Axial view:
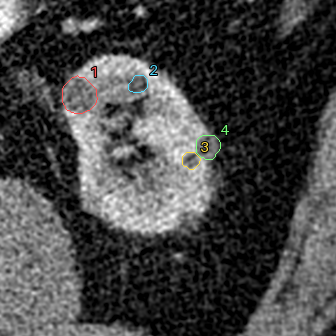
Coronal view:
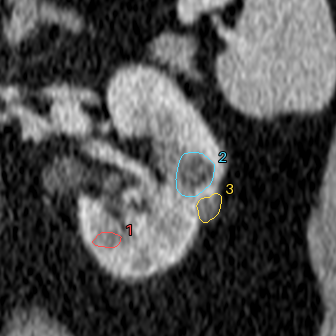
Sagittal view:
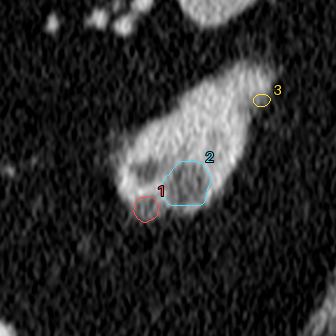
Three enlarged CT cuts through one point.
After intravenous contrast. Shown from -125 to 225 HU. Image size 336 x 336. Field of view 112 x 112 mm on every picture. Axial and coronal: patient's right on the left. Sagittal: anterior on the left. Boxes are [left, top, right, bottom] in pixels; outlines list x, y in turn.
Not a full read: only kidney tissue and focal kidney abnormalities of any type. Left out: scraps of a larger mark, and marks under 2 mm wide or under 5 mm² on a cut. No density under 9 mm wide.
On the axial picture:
Left kidney tissue: outline [97, 56, 125, 56, 127, 58, 136, 58, 155, 67, 162, 74, 166, 74, 181, 93, 188, 98, 189, 104, 200, 117, 211, 136, 203, 137, 198, 141, 198, 153, 201, 156, 213, 159, 214, 190, 207, 200, 202, 212, 192, 208, 180, 210, 174, 217, 174, 228, 165, 235, 137, 237, 107, 226, 106, 223, 95, 214, 94, 208, 81, 193, 81, 142, 74, 130, 73, 124, 64, 115, 62, 104, 65, 104, 68, 109, 75, 112, 82, 112, 89, 109, 94, 104, 96, 99, 95, 90, 84, 79, 79, 79, 75, 77, 75, 74].
1. 12 x 11 mm focal lesion of the left kidney, anteromedial part, about 35 HU inside, darker than the nearby kidney tissue (about 90 HU).
2. Focal lesion of the left kidney, anterior part, 6 x 5 mm.
3. The left kidney has a focal lesion of 5 x 5 mm, lateral part.
4. The left kidney has a focal lesion of 8 x 8 mm, lateral part.
Marked but not outlined on the picture:
Left renal focal lesion, at [172, 206, 204, 235]; only its edge is cut here.
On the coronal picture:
Left kidney tissue: outline [134, 68, 147, 69, 162, 75, 172, 82, 185, 95, 195, 111, 200, 115, 203, 122, 210, 129, 222, 152, 222, 175, 218, 193, 210, 199, 202, 200, 198, 206, 204, 225, 197, 233, 193, 242, 193, 247, 189, 251, 188, 256, 161, 275, 153, 276, 140, 283, 129, 283, 124, 279, 119, 279, 108, 274, 98, 265, 92, 251, 86, 247, 78, 216, 81, 202, 87, 202, 102, 204, 112, 213, 120, 217, 126, 219, 131, 218, 148, 206, 159, 187, 162, 166, 155, 143, 149, 137, 121, 136, 110, 120, 109, 108, 107, 105, 108, 93, 114, 81, 121, 73].
1. The left kidney has a focal lesion of 9 x 5 mm, medial lower third.
2. 14 x 12 mm focal lesion of the left kidney, middle third.
3. The left kidney has a focal lesion of 10 x 7 mm, lateral part.
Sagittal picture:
Left kidney tissue: outline [256, 69, 261, 69, 269, 75, 269, 94, 267, 96, 260, 96, 256, 99, 255, 103, 257, 112, 249, 125, 249, 135, 245, 153, 236, 170, 225, 184, 215, 191, 213, 198, 206, 202, 204, 198, 209, 179, 203, 168, 198, 164, 181, 164, 166, 180, 164, 184, 164, 192, 171, 203, 196, 204, 198, 205, 197, 212, 191, 214, 165, 213, 159, 215, 156, 211, 157, 206, 151, 199, 140, 200, 137, 207, 131, 209, 122, 190, 119, 176, 119, 165, 129, 142, 148, 124, 164, 115, 172, 113, 185, 97, 199, 90, 211, 79, 220, 78, 226, 74, 235, 72, 252, 72].
1. 8 x 7 mm focal lesion of the left kidney.
2. The left kidney has a focal lesion of 16 x 14 mm.
3. Left renal focal lesion, smaller than 5 mm in this plane.
Marked but not outlined on the picture:
The left kidney has a focal lesion of 10 x 8 mm, at [134, 157, 163, 187].
The focal lesion at [196, 135, 221, 160] (axial), [196, 193, 222, 223] (coronal) and [133, 196, 160, 223] (sagittal) is one and the same: left kidney, lateral part, at the junction of the lower third and middle third, 7 x 8 x 9 mm (transverse x AP x craniocaudal).